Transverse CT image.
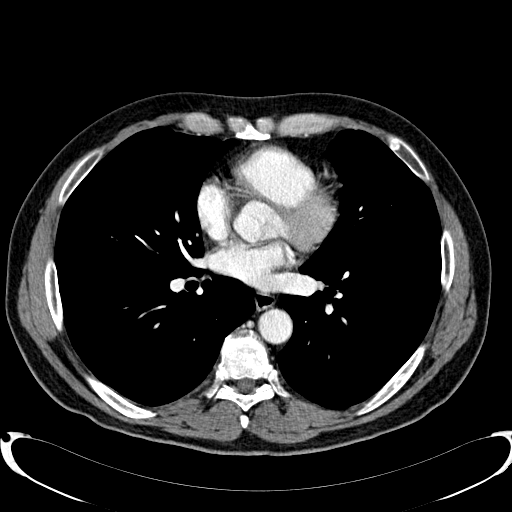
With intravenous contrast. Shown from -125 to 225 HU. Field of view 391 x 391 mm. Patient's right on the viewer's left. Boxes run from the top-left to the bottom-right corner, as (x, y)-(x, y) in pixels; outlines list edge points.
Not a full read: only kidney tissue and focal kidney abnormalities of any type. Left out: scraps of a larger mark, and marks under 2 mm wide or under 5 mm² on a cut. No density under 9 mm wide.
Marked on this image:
This slice is about 14 cm above the level of the kidney and shows no kidney.